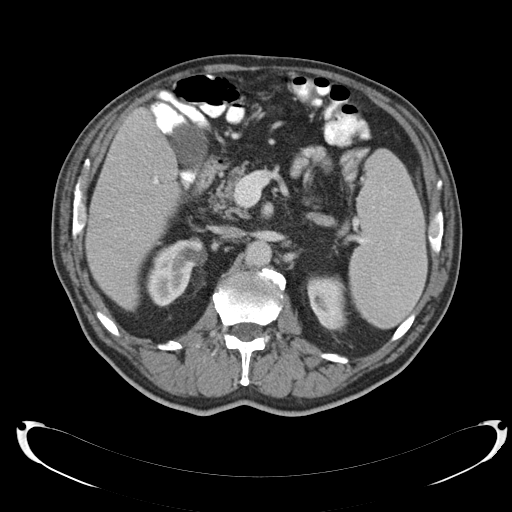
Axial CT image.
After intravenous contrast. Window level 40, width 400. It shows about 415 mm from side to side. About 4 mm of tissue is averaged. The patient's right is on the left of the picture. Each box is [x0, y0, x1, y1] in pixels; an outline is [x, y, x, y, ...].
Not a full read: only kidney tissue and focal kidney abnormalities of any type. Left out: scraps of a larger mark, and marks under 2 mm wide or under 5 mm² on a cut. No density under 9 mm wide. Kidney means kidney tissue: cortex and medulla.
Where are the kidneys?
Right kidney tissue: outline [180, 240, 195, 240, 201, 243, 206, 250, 203, 249, 200, 252, 196, 252, 188, 248, 183, 253, 183, 255, 187, 260, 196, 263, 192, 271, 189, 283, 178, 298, 170, 304, 160, 306, 156, 304, 149, 293, 149, 278, 151, 270, 157, 255, 167, 246]; the slice crosses its upper pole. Left kidney tissue: outline [313, 278, 334, 278, 342, 284, 344, 326, 341, 331, 331, 331, 330, 329, 323, 327, 318, 321, 315, 313, 313, 312, 307, 290, 308, 281], cut through its upper pole.
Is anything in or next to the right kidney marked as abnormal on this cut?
Yes. Abnormality of the right kidney, anteromedial part, 20 by 15 mm, at [182, 247, 208, 267]; about 20 HU inside, hypodense to the adjacent parenchyma (105 HU). The right kidney has an abnormality of 12 by 10 mm, medial part, at [192, 272, 205, 288]; average density -50 HU, darker than the nearby kidney tissue (about 140 HU).
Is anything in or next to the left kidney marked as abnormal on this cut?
Yes. The left kidney has an abnormality of 6 by 4 mm, medial part, at [314, 295, 320, 304].